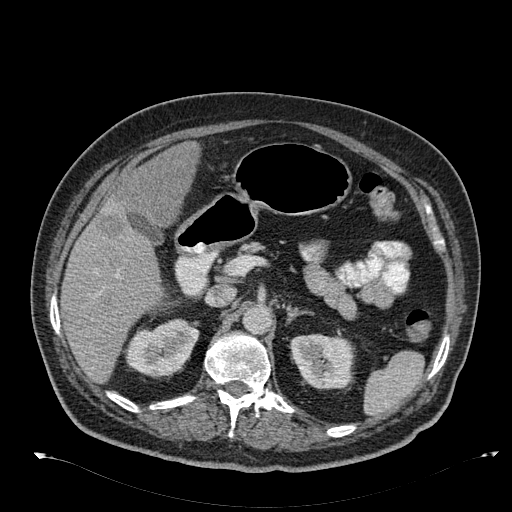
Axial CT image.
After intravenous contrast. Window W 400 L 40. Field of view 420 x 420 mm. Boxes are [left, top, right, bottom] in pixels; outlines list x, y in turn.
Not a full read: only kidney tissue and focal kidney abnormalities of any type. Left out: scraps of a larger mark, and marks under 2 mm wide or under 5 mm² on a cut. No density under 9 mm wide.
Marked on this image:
The right renal parenchyma is at [125, 317, 201, 379]; the slice crosses its upper third. Left kidney tissue: [288, 332, 356, 391], at the level of its upper third.
[{"finding": "lesion", "kidney": "right", "site": "posterior part", "size": "8 x 6 mm", "location": "[150, 369, 160, 378]"},
{"finding": "lesion", "kidney": "left", "notes": "under 5 mm on this cut", "location": "[321, 381, 326, 387]"}]